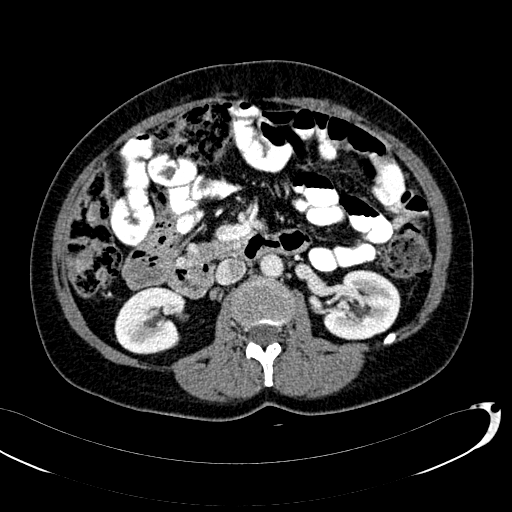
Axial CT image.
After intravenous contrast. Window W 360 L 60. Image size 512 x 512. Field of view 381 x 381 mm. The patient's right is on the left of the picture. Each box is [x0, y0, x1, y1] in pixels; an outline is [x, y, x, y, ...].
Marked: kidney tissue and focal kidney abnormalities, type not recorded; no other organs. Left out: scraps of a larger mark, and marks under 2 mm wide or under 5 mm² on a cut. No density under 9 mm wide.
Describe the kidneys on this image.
Right kidney tissue: [113, 286, 187, 355]. Left kidney [323, 268, 402, 341], at the level of its interpolar region.
No focal abnormality is marked in either kidney on this image.